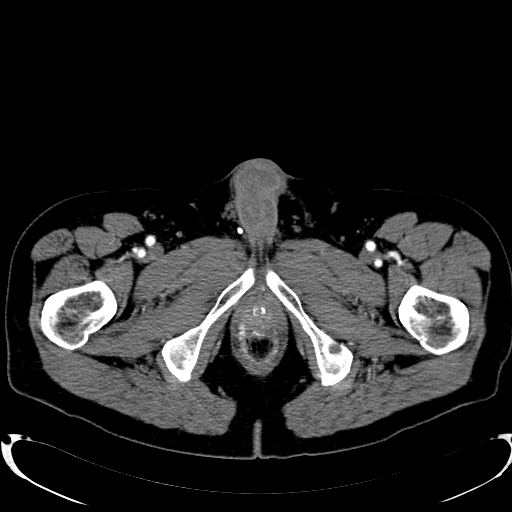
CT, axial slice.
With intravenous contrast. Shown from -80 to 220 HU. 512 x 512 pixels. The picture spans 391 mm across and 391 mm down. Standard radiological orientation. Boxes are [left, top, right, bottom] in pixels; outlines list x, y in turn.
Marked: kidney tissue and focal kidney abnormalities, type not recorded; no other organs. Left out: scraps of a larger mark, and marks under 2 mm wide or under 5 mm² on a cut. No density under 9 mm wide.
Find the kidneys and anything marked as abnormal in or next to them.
The slice lies below the level of the kidney, by about 21 cm; no kidney tissue is cut.